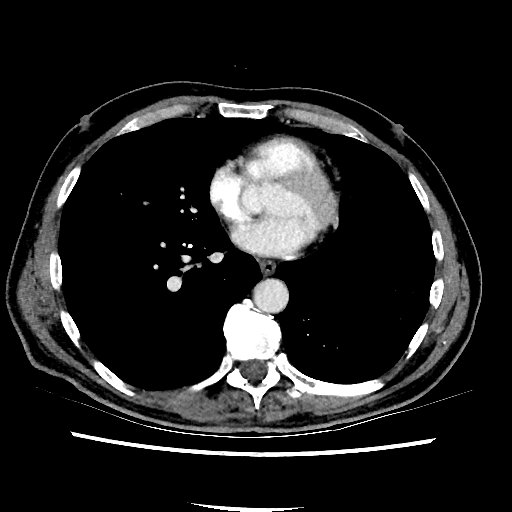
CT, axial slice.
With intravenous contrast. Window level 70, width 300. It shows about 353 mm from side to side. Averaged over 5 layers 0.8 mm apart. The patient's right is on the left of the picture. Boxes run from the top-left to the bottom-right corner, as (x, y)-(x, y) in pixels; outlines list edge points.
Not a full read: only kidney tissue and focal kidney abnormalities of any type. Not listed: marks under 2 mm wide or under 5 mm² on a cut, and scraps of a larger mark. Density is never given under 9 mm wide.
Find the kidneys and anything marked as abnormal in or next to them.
The slice lies above the level of the kidneys, by roughly 8 cm; no kidney tissue is cut.